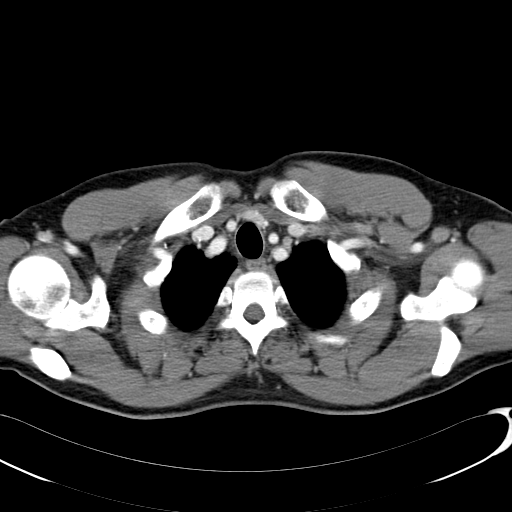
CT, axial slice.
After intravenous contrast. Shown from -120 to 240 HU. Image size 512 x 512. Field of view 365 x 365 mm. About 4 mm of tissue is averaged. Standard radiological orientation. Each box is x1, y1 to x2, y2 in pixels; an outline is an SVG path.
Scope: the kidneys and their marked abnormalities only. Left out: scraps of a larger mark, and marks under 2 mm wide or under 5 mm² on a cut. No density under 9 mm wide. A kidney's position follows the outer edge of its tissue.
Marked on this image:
This slice is roughly 27 cm above the level of the kidneys and shows no kidney.